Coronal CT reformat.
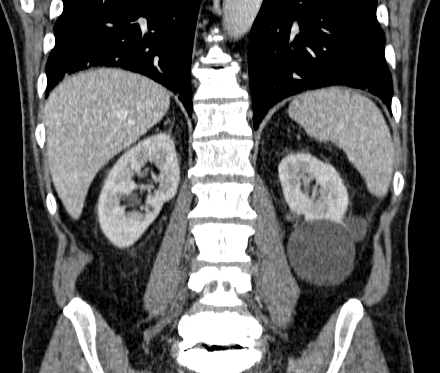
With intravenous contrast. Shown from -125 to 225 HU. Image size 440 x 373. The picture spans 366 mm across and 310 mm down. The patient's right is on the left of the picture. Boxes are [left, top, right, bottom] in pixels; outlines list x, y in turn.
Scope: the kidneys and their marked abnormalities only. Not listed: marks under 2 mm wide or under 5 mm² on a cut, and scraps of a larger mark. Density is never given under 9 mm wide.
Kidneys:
Right kidney tissue: outline [159, 132, 165, 132, 170, 137, 172, 137, 174, 141, 174, 150, 177, 155, 180, 166, 180, 180, 177, 191, 174, 198, 165, 202, 160, 208, 157, 218, 146, 229, 144, 233, 130, 247, 126, 247, 124, 249, 112, 243, 102, 231, 102, 226, 98, 213, 98, 200, 100, 197, 100, 193, 109, 171, 116, 162, 128, 150, 148, 137, 151, 137]. Left kidney tissue: outline [291, 153, 308, 153, 323, 162, 329, 162, 338, 171, 347, 191, 348, 205, 342, 215, 345, 217, 343, 222, 346, 224, 346, 227, 331, 220, 312, 220, 310, 222, 305, 222, 303, 216, 294, 211, 288, 205, 283, 187, 280, 182, 280, 176, 278, 171, 280, 163, 285, 157].
| Finding and side | Description | Size on this cut | Attenuation | Position |
|---|---|---|---|---|
| lesion, left kidney | - | 73 x 61 mm | about 5 HU inside, close to water in density, lower than the kidney tissue beside it (about 120 HU) | outline [353, 216, 360, 216, 364, 218, 367, 222, 368, 229, 364, 240, 362, 242, 358, 242, 355, 245, 355, 265, 349, 278, 334, 287, 320, 287, 318, 285, 313, 285, 300, 279, 293, 269, 287, 256, 287, 245, 294, 228, 303, 222, 309, 222, 311, 220, 332, 220, 345, 227, 346, 225, 343, 223, 344, 219, 351, 218] |
The right kidney shows no marked lesion here.